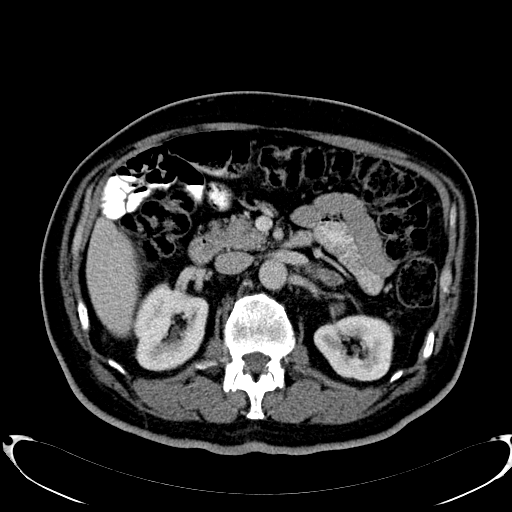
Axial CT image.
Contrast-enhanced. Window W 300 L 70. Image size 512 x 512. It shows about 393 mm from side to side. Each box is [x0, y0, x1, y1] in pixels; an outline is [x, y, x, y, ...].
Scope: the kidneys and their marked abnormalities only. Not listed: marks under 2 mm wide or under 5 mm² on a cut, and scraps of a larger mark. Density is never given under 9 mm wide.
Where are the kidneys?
Right kidney tissue: outline [160, 284, 167, 284, 172, 291, 181, 291, 185, 292, 187, 296, 202, 298, 206, 301, 208, 313, 205, 325, 205, 334, 203, 335, 201, 343, 199, 344, 199, 347, 195, 351, 193, 356, 188, 361, 182, 363, 180, 366, 156, 370, 147, 369, 146, 367, 139, 365, 137, 360, 137, 348, 139, 340, 137, 335, 135, 334, 135, 319, 137, 318, 139, 307, 141, 306, 142, 301, 145, 299, 147, 294]. Left kidney tissue: outline [354, 315, 365, 315, 366, 317, 382, 319, 391, 328, 393, 335, 391, 366, 390, 370, 382, 378, 371, 381, 361, 381, 359, 379, 341, 377, 339, 374, 336, 373, 334, 368, 331, 366, 331, 364, 324, 357, 324, 355, 320, 352, 317, 345, 315, 344, 314, 334, 320, 327, 326, 326, 327, 324, 333, 324, 341, 319, 353, 317].
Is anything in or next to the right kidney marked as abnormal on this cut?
No. No focal abnormality is marked in the right kidney on this image.
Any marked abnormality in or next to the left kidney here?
No. No focal abnormality is marked in the left kidney on this image.